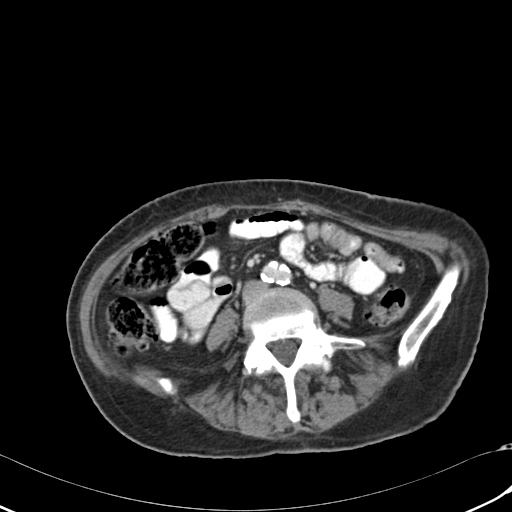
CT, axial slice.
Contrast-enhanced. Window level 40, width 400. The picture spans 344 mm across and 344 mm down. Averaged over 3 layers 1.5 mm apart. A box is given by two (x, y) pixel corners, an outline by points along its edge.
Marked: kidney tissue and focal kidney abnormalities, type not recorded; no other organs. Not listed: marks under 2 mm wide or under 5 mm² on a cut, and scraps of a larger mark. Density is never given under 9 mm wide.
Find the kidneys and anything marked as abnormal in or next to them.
No kidney is on this slice, which lies less than 3 cm below the level of the kidneys.